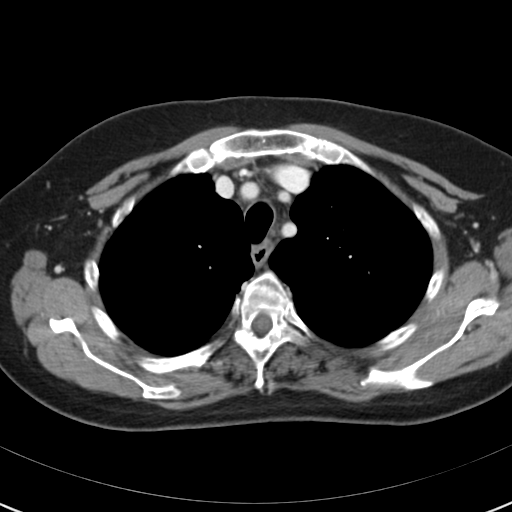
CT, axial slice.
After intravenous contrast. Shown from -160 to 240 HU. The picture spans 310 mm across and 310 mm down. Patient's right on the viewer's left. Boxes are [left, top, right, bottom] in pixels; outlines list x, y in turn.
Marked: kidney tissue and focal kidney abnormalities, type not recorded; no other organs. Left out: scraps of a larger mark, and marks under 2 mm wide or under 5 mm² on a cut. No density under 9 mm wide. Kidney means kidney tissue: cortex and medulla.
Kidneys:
This slice is about 20 cm above the level of the kidneys and shows no kidney.